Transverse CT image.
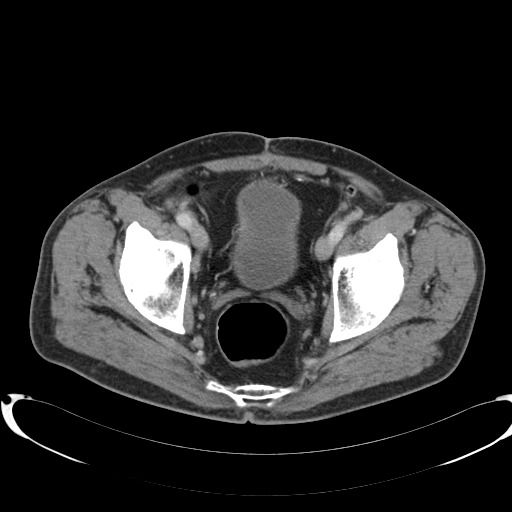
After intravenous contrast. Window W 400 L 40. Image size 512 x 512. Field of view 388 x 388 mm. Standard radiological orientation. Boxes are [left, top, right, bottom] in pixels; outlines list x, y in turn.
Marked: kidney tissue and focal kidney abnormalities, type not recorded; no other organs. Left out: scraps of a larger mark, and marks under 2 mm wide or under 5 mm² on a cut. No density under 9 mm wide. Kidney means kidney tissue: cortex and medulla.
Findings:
The slice lies below the level of the kidneys, by roughly 12 cm; no kidney tissue is cut.